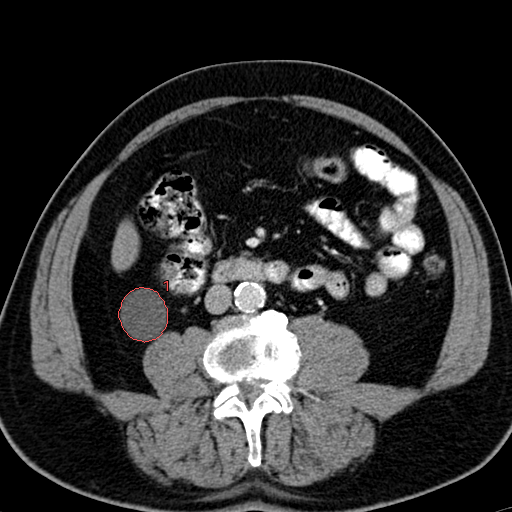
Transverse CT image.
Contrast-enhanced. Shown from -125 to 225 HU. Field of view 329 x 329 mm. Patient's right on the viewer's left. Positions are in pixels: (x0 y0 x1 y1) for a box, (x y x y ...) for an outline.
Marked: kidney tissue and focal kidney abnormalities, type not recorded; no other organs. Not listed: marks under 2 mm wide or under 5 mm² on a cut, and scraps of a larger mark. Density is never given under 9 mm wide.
On the right, this cut meets only the focal lesion; it joins the kidney tissue on other slices. The left kidney is not seen on this cut.
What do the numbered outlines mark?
1. The right kidney has a focal lesion of 33 x 30 mm, average density 15 HU, near water density.